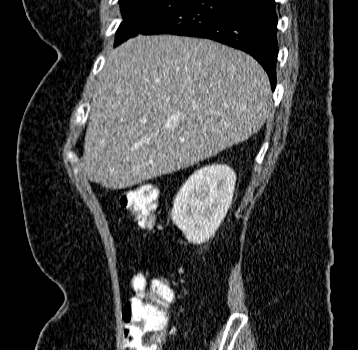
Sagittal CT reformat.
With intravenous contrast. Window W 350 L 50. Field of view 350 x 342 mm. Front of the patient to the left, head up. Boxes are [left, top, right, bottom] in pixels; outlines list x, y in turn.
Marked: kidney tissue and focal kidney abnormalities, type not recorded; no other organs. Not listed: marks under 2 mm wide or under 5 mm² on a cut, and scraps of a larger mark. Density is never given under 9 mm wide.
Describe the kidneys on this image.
Right kidney tissue: outline [221, 164, 224, 166, 227, 166, 233, 172, 235, 177, 233, 200, 230, 202, 229, 207, 219, 226, 206, 241, 203, 241, 201, 243, 189, 241, 184, 231, 174, 221, 174, 204, 182, 188, 192, 177, 192, 175, 207, 167, 219, 166].
The right kidney shows no marked focal lesion here.